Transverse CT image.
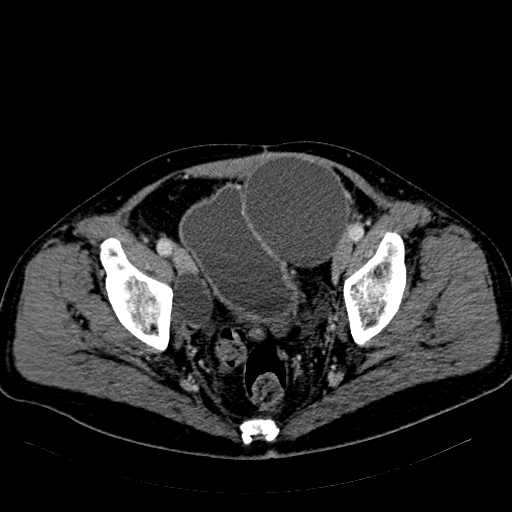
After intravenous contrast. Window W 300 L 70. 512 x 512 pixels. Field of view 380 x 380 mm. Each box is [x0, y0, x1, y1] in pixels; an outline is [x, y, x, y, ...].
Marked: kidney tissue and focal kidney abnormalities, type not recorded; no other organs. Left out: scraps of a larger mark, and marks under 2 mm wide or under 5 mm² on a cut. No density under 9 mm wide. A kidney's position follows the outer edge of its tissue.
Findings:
No kidney is on this slice, which lies roughly 12 cm below the level of the kidneys.